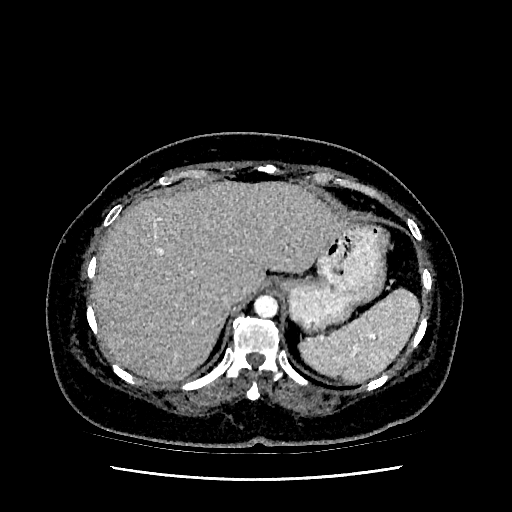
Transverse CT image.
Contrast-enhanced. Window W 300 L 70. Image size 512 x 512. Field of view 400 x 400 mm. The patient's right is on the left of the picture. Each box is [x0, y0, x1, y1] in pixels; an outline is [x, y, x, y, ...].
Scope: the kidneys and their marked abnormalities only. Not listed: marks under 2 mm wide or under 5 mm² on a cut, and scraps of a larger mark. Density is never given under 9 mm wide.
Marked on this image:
The slice lies above the level of the kidneys, by about 3 cm; no kidney tissue is cut.